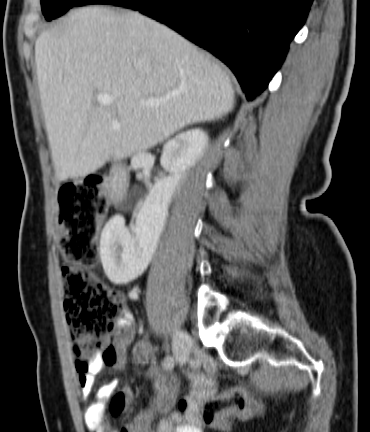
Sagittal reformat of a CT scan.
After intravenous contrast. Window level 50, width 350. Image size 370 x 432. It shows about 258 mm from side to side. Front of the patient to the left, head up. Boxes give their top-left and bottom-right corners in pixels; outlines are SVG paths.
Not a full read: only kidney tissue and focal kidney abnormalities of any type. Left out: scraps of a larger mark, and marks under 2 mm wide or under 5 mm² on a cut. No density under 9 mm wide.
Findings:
Right kidney x1=97 y1=127 x2=211 y2=286.
The right kidney shows no marked focal abnormality here.